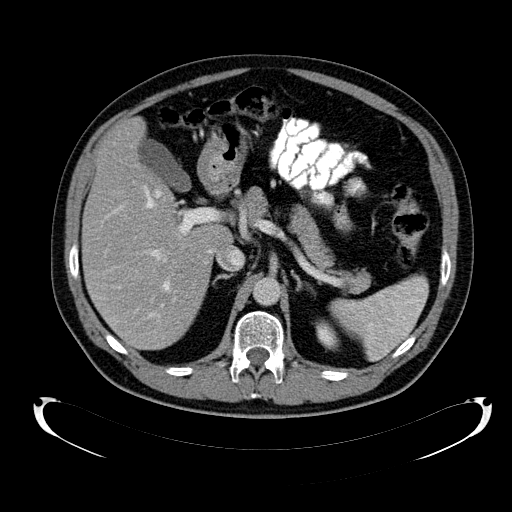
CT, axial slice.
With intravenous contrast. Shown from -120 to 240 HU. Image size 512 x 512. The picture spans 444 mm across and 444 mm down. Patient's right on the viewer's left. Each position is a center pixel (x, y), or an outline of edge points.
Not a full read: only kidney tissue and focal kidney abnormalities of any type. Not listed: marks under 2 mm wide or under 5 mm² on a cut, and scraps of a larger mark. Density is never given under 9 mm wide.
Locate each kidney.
No right kidney on this image. Left kidney tissue: outline (320, 323) (324, 323) (328, 325) (334, 331) (337, 338) (337, 345) (335, 347) (329, 347) (323, 344) (318, 339) (317, 326), at the level of its upper pole.
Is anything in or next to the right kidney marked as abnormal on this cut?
No.
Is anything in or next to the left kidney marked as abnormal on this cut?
No. No focal abnormality is marked in the left kidney on this image.